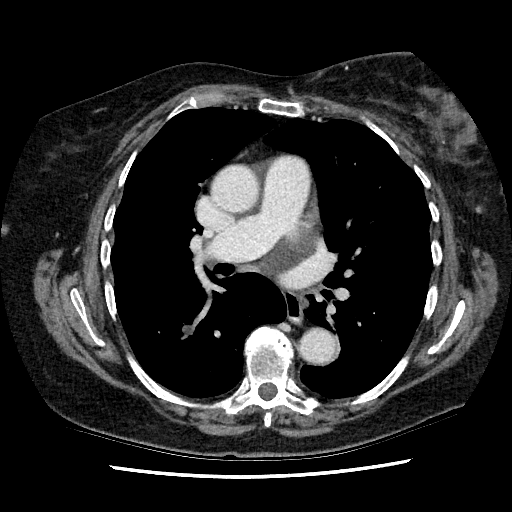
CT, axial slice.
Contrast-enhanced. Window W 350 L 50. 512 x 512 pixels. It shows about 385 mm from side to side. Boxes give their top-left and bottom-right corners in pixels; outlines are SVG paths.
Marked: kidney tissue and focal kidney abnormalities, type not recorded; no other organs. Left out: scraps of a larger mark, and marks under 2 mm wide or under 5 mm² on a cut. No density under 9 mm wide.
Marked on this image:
No kidney is on this slice, which lies about 9 cm above the level of the kidneys.